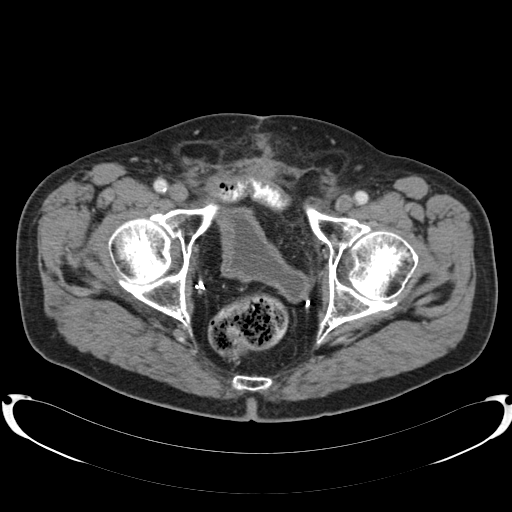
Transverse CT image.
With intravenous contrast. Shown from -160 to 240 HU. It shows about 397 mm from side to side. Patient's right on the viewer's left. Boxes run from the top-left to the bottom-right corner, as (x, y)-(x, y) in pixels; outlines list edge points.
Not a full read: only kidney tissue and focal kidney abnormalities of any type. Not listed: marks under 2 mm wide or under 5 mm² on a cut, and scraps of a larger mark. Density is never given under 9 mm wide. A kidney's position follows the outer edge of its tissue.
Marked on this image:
The slice lies below the level of the kidneys, by about 16 cm; no kidney tissue is cut.